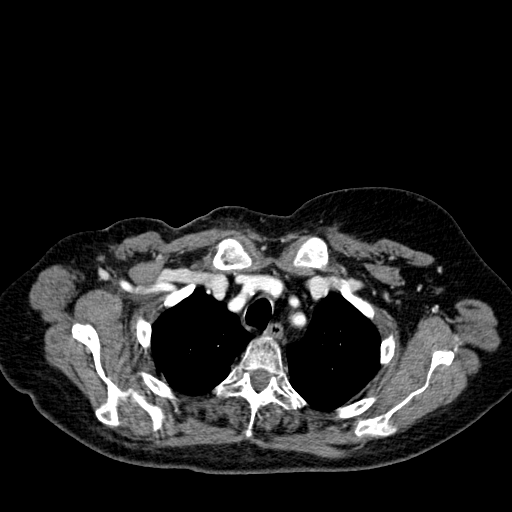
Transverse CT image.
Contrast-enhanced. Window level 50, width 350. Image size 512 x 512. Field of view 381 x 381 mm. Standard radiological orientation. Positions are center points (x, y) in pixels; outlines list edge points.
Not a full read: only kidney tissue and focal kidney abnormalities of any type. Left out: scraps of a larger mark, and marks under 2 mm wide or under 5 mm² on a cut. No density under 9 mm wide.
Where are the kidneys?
This slice is roughly 18 cm above the level of the kidneys and shows no kidney.
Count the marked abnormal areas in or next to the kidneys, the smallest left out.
None.